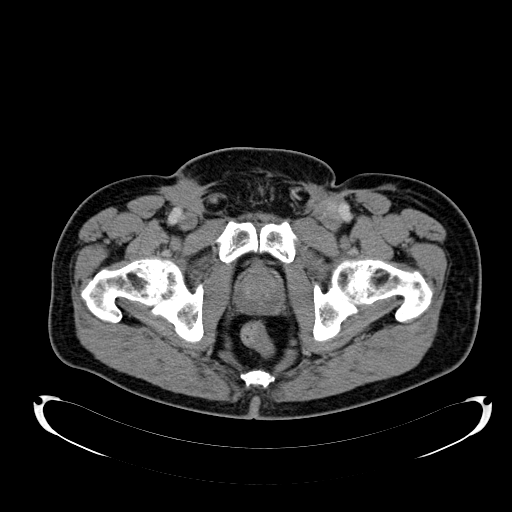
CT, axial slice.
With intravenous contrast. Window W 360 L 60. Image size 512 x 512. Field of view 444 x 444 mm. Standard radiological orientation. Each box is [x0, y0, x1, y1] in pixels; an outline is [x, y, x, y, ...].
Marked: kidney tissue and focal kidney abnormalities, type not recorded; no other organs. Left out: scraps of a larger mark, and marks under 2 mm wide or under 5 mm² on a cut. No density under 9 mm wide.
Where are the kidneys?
The slice lies below the level of the kidneys, by roughly 19 cm; no kidney tissue is cut.
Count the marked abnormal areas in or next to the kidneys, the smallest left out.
None.